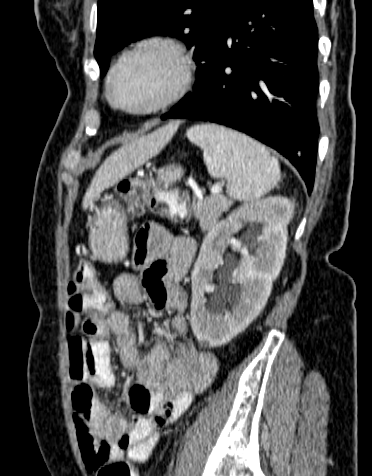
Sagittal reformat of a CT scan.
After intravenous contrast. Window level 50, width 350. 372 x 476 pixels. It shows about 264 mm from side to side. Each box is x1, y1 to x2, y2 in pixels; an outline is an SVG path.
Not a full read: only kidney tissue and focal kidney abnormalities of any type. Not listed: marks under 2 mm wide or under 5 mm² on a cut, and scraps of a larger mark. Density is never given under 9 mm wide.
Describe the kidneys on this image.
Left kidney tissue: outline M266 197H286L291 201H294V214L290 222V233L286 251V258L281 268L279 277L273 283L272 290L270 292L269 298L263 311L253 321L249 328L245 332H243L230 341L227 345H224L218 349H210V344L208 341L202 340L200 342L196 340L190 322L191 273L195 261L200 252L203 239L204 237H207L211 230L220 224L235 209L244 205L247 201H261Z.
- The left kidney has a lesion of 8 by 7 mm, anterior lower third, at x1=198 y1=338 x2=211 y2=350.